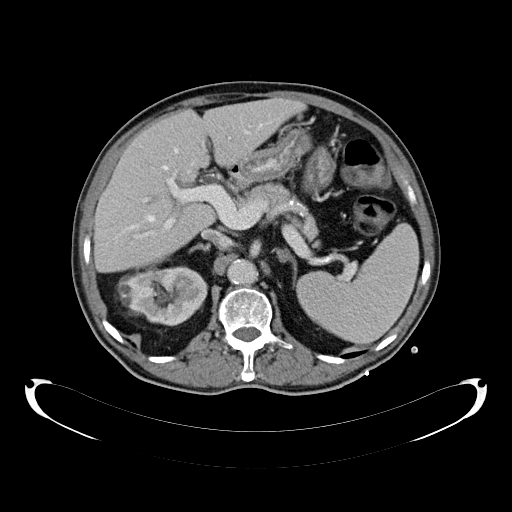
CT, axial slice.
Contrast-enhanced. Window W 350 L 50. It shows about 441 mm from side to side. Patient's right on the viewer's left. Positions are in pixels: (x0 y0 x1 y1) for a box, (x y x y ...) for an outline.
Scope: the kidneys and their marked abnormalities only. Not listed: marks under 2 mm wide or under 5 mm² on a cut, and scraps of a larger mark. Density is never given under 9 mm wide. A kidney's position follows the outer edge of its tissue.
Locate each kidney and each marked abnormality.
Right kidney tissue: outline (173 267 188 267 193 271 198 272 205 280 208 286 208 294 199 311 196 311 192 314 193 316 175 326 169 326 161 323 151 323 142 316 137 316 129 308 132 303 132 299 129 297 132 293 132 289 126 283 129 278 133 278 137 273 150 273). The left kidney is not seen on this cut.
- Right renal lesion, at (119 282 133 296); seen only at its margin on this cut.
- 14 by 6 mm lesion of the right kidney, at (119 272 136 283).
- 10 by 9 mm lesion of the right kidney, at (121 295 133 308).